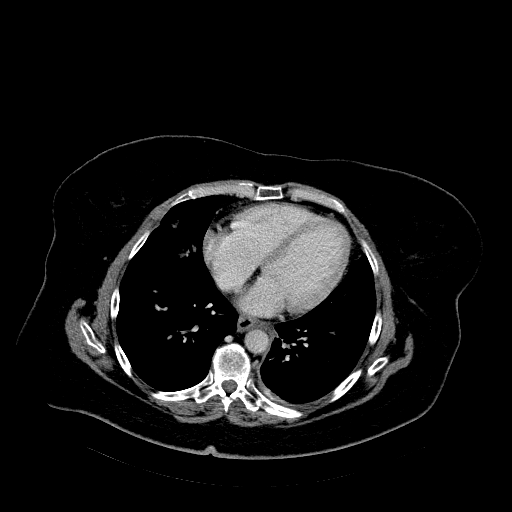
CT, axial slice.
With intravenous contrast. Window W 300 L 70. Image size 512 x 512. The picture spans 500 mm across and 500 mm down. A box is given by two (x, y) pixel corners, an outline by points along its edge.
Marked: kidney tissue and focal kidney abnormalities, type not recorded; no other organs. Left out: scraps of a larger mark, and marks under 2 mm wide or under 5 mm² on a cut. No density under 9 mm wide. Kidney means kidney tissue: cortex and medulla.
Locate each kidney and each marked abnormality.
No kidney is on this slice, which lies about 10 cm above the level of the kidneys.